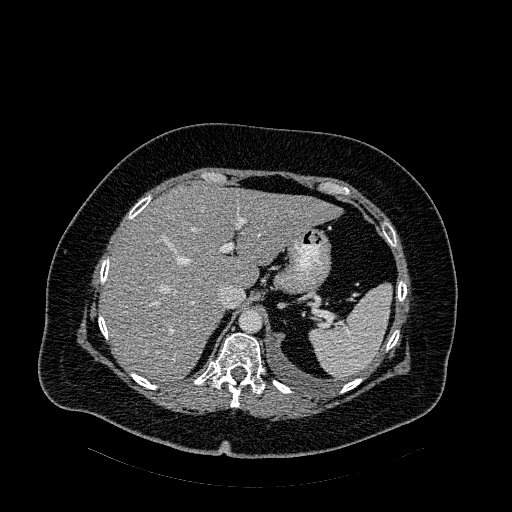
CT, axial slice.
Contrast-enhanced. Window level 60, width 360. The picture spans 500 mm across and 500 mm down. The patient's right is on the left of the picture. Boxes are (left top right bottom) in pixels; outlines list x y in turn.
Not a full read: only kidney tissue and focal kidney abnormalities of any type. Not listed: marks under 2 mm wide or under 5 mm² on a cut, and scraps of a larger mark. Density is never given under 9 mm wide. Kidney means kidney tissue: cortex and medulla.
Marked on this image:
No kidney is on this slice, which lies less than 3 cm above the level of the kidneys.